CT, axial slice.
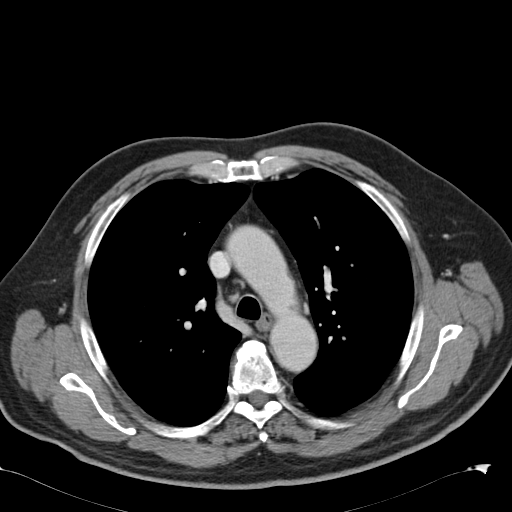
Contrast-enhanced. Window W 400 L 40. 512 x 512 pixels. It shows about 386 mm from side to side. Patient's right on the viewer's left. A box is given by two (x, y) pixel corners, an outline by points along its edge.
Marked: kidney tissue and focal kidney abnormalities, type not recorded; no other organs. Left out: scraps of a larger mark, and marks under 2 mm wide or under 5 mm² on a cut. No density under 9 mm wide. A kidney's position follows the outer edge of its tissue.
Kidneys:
The slice lies above the level of the kidney, by roughly 22 cm; no kidney tissue is cut.